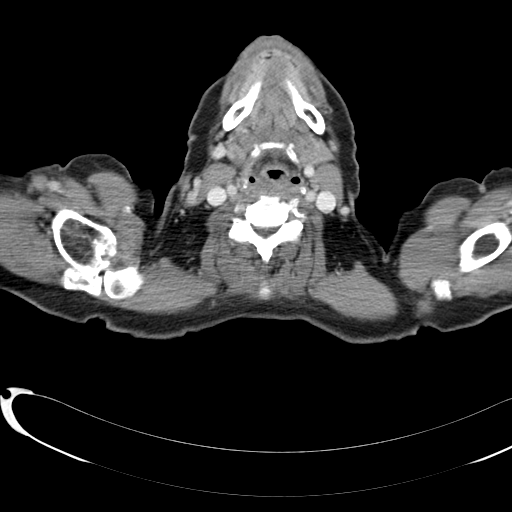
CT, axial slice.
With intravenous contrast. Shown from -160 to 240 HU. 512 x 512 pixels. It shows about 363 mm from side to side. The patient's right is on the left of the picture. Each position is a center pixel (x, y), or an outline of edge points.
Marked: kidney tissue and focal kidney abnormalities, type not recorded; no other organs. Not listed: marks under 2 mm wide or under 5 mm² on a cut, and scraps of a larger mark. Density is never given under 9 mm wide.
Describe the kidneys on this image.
This slice is about 29 cm above the level of the kidneys and shows no kidney.